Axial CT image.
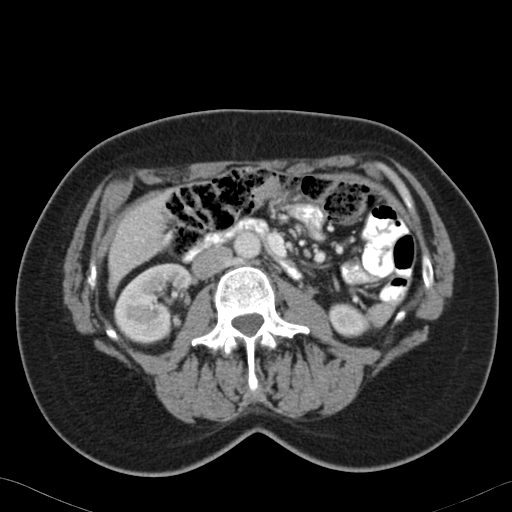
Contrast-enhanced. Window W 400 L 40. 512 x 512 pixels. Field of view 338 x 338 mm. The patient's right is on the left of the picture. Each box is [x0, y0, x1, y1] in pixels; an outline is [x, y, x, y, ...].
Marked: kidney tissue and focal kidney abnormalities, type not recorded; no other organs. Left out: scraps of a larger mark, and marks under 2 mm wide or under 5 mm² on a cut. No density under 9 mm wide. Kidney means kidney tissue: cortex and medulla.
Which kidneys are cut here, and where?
Right kidney tissue: outline [161, 264, 179, 264, 180, 266, 189, 271, 190, 286, 187, 289, 175, 288, 173, 286, 173, 283, 168, 282, 168, 279, 167, 279, 166, 287, 155, 293, 151, 308, 155, 311, 169, 311, 171, 327, 170, 333, 165, 338, 156, 342, 137, 343, 127, 338, 119, 328, 115, 321, 115, 307, 122, 292, 132, 280, 138, 277, 146, 270], cut through its interpolar region. Left kidney tissue: outline [337, 305, 348, 305, 362, 312, 369, 320, 369, 327, 363, 333, 357, 336, 347, 337, 339, 334, 333, 327, 329, 316, 330, 310, 334, 306], cut through its lower pole.
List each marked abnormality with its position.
No focal abnormality is recorded in either kidney on this cut.